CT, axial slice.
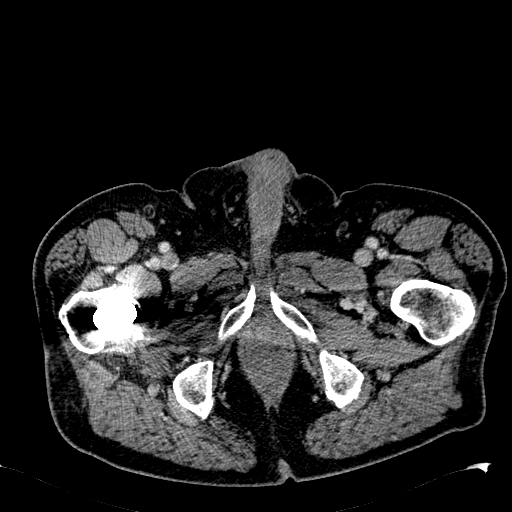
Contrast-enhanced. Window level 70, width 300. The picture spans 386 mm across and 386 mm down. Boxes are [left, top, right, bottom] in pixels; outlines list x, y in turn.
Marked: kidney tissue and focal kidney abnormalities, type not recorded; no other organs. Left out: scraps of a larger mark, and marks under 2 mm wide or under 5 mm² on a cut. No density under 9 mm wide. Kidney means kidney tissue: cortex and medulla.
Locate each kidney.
No kidney is on this slice, which lies roughly 18 cm below the level of the kidney.
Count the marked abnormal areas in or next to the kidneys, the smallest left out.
None.